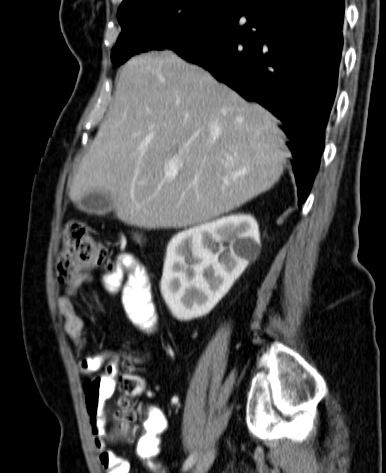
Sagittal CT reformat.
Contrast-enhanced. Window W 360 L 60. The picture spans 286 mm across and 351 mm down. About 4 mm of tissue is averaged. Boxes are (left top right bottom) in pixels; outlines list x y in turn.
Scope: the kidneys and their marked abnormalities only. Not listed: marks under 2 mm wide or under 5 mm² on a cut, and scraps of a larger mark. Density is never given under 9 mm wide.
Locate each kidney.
Right kidney tissue: outline (231 213 244 213 252 216 257 220 259 226 260 244 258 245 253 239 249 237 240 238 235 241 232 246 234 253 237 256 249 261 244 272 207 315 203 315 188 320 180 320 173 314 166 302 165 296 162 293 161 284 168 247 173 237 179 231 203 224 218 217).
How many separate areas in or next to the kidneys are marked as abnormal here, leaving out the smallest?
One.
- Focal abnormality of the right kidney, posterior part, 21 x 17 mm, at (231 236 261 262); attenuation near 15 HU, near water density, hypodense to the adjacent parenchyma (85 HU).